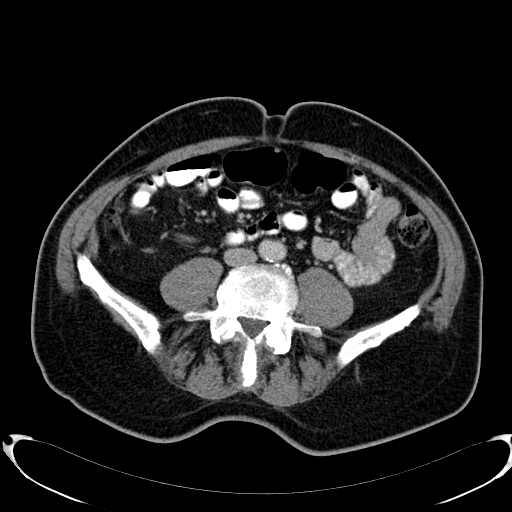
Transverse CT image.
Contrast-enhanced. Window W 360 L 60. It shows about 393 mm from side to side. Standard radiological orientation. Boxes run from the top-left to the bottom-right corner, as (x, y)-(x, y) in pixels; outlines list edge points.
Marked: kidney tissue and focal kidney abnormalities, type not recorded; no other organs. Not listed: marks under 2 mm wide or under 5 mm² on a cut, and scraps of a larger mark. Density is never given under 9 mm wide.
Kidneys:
This slice is less than 3 cm below the level of the kidneys and shows no kidney.